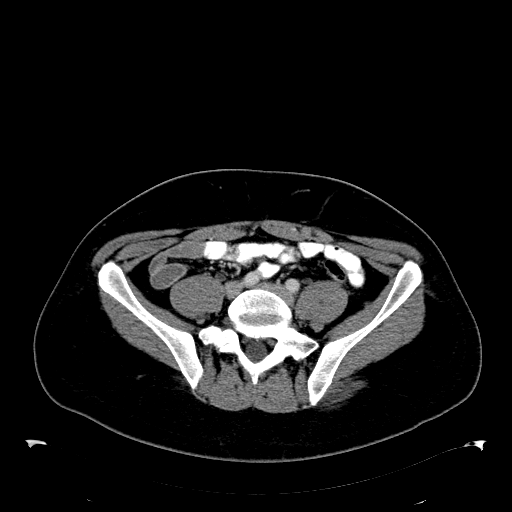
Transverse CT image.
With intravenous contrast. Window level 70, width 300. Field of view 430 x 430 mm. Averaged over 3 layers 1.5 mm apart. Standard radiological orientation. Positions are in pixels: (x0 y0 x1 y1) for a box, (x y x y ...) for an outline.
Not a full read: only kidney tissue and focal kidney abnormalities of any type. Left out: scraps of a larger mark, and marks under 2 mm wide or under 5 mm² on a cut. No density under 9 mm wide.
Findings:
The slice lies below the level of the kidneys, by about 8 cm; no kidney tissue is cut.